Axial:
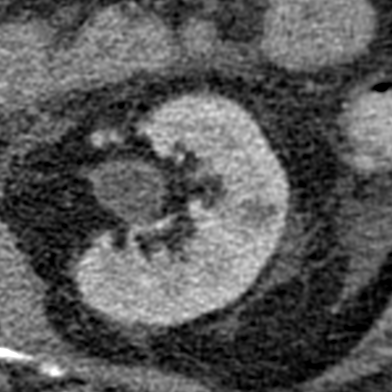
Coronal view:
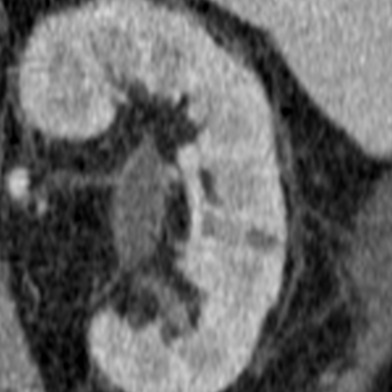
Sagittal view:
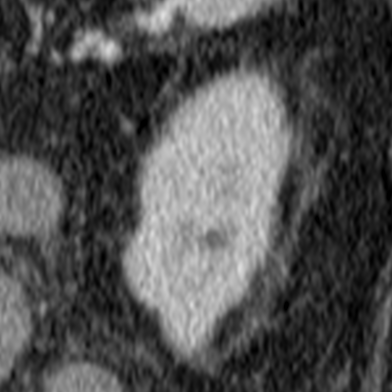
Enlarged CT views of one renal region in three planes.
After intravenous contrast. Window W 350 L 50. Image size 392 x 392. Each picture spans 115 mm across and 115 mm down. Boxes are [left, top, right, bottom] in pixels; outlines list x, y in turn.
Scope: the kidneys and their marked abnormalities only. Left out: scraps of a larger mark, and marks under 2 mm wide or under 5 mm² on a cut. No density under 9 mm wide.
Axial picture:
Left kidney tissue: outline [178, 96, 221, 96, 224, 101, 231, 101, 243, 107, 243, 110, 252, 119, 256, 120, 256, 125, 261, 130, 262, 136, 269, 141, 272, 152, 277, 154, 290, 186, 290, 205, 285, 213, 282, 240, 277, 247, 277, 252, 269, 258, 269, 263, 261, 269, 256, 279, 256, 284, 250, 287, 242, 298, 229, 303, 227, 308, 200, 314, 197, 319, 187, 322, 167, 324, 164, 329, 154, 329, 152, 324, 123, 324, 115, 322, 108, 319, 105, 314, 88, 307, 83, 297, 83, 292, 78, 289, 78, 283, 75, 279, 75, 265, 78, 257, 86, 251, 92, 250, 100, 240, 108, 238, 113, 245, 117, 246, 118, 250, 121, 250, 123, 246, 130, 245, 134, 250, 142, 253, 162, 253, 166, 256, 178, 256, 185, 249, 185, 244, 190, 239, 193, 231, 189, 210, 191, 204, 198, 203, 203, 206, 212, 206, 219, 202, 222, 194, 222, 184, 215, 180, 214, 176, 204, 169, 203, 165, 197, 159, 194, 159, 189, 151, 182, 148, 153, 146, 151, 144, 151, 136, 154, 133, 151, 129, 151, 118, 154, 112, 158, 111, 159, 107, 175, 101], at the level of its mid portion.
- The left kidney has a focal lesion of 9 by 6 mm, lateral part, at [244, 199, 278, 224].
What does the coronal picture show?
Left kidney tissue: outline [91, 0, 152, 0, 160, 6, 179, 8, 201, 26, 207, 28, 209, 33, 222, 46, 236, 57, 242, 59, 259, 79, 269, 99, 272, 115, 272, 135, 276, 142, 280, 164, 283, 208, 285, 211, 286, 242, 283, 278, 278, 298, 273, 304, 266, 322, 261, 327, 256, 351, 246, 366, 246, 371, 222, 391, 120, 391, 115, 385, 109, 383, 99, 372, 88, 348, 89, 325, 93, 321, 94, 315, 105, 308, 113, 308, 121, 313, 128, 314, 135, 322, 149, 324, 156, 332, 163, 333, 167, 337, 175, 335, 181, 319, 191, 322, 198, 315, 198, 295, 181, 268, 181, 255, 190, 236, 191, 206, 186, 184, 180, 175, 179, 155, 180, 151, 198, 135, 198, 125, 192, 117, 189, 101, 183, 98, 168, 98, 163, 95, 154, 95, 137, 85, 132, 85, 125, 91, 124, 101, 109, 128, 95, 139, 44, 139, 37, 130, 28, 126, 20, 109, 18, 68, 21, 54, 28, 43, 29, 37, 43, 17, 61, 12, 68, 7, 82, 6].
Focal lesion of the left kidney, 8 by 5 mm, at [244, 229, 275, 248].
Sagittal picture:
Left kidney tissue: outline [232, 77, 264, 78, 276, 90, 279, 99, 284, 105, 287, 130, 290, 136, 290, 152, 277, 195, 275, 228, 272, 234, 271, 249, 266, 259, 255, 272, 242, 300, 222, 317, 212, 330, 208, 341, 194, 352, 179, 353, 175, 351, 165, 337, 159, 321, 131, 290, 125, 270, 125, 253, 141, 217, 141, 172, 153, 147, 164, 131, 171, 126, 175, 115, 189, 100, 195, 98, 213, 83].
Focal lesion of the left kidney, at [203, 229, 224, 248]; under 5 mm on this cut.
Axial [244, 199, 278, 224], coronal [244, 229, 275, 248] and sagittal [203, 229, 224, 248] show the same focal lesion: left kidney, lateral part, at the junction of the lower pole and mid portion, 9 mm wide, 6 mm deep and 4 mm tall on these cuts.